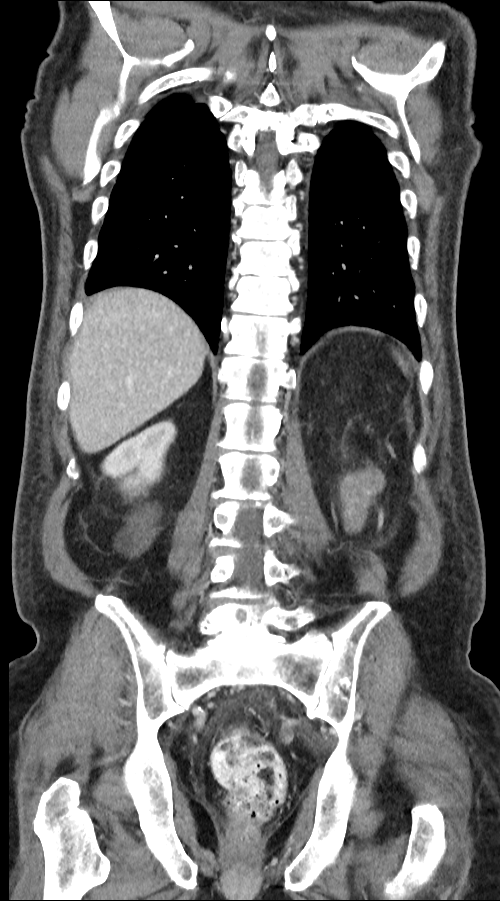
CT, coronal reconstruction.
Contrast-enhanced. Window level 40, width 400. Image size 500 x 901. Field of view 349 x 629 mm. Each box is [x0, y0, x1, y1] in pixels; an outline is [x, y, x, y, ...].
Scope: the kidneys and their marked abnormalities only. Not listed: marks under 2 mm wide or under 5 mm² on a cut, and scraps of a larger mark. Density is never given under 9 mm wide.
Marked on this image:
Right kidney tissue: [100, 418, 178, 501]. On the left, this cut meets only the lesion; it joins the kidney tissue on other slices.
The left kidney has a lesion of 48 by 27 mm, at [340, 467, 387, 533]; mean about 65 HU.
No lesion is recorded in the right kidney on this cut.